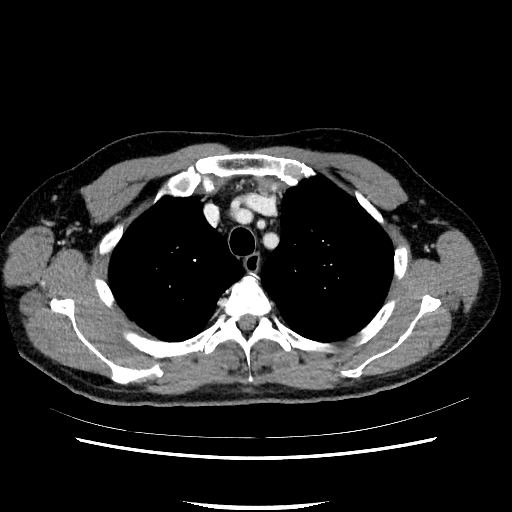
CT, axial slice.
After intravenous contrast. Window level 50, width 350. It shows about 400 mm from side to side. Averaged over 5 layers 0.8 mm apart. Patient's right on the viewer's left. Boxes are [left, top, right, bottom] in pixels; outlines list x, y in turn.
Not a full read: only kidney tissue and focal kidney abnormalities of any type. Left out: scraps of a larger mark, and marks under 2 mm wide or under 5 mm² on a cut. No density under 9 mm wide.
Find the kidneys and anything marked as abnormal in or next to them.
This slice is about 22 cm above the level of the kidneys and shows no kidney.